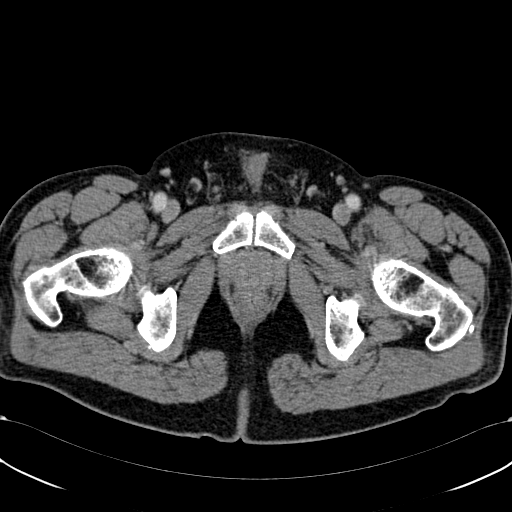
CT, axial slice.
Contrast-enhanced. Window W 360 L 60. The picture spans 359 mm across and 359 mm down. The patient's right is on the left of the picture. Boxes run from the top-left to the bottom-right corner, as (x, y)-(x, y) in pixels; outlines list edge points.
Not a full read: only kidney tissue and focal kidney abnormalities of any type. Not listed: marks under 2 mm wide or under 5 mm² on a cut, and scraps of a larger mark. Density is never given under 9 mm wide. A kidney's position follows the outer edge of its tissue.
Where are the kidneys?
No kidney is on this slice, which lies about 18 cm below the level of the kidneys.
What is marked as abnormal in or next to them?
None.